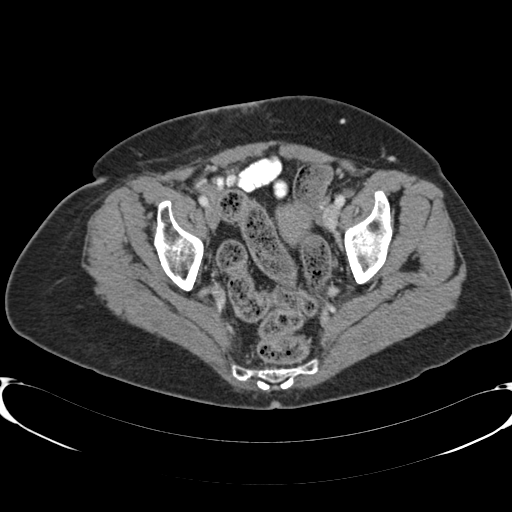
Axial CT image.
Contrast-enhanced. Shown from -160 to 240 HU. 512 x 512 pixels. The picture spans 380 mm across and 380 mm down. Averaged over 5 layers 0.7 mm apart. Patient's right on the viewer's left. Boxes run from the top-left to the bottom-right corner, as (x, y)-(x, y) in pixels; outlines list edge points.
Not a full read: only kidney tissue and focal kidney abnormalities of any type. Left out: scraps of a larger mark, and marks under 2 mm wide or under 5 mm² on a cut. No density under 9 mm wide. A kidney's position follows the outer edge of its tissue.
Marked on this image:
The slice lies below the level of the kidneys, by roughly 12 cm; no kidney tissue is cut.